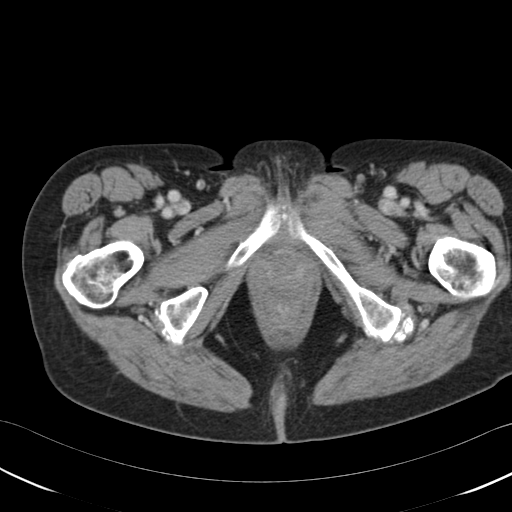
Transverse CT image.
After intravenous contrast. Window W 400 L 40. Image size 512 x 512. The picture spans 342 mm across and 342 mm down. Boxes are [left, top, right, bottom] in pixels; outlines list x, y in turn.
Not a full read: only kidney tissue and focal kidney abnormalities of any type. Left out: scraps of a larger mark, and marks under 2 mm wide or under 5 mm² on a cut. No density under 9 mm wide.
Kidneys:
No kidney is on this slice, which lies roughly 18 cm below the level of the kidneys.